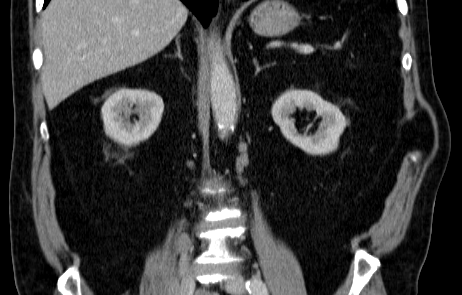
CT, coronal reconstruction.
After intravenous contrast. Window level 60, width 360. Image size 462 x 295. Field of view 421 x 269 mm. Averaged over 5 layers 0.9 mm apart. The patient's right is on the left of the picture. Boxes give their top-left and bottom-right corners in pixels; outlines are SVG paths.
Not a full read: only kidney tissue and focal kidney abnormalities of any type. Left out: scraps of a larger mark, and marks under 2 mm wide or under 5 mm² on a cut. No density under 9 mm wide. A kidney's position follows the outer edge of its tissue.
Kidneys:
Right kidney tissue: outline M118 88L146 89L153 91L162 98L164 104L162 117L157 128L147 140L135 145L123 146L113 140L104 130V120L101 114L102 105L107 98Z. Left kidney tissue: outline M296 89L312 91L318 94L324 100L335 104L342 111L347 123L341 135V140L337 149L324 155H311L305 153L297 145L289 141L283 132L275 124L271 110L276 100L285 91Z.
No lesion is recorded in either kidney on this cut.